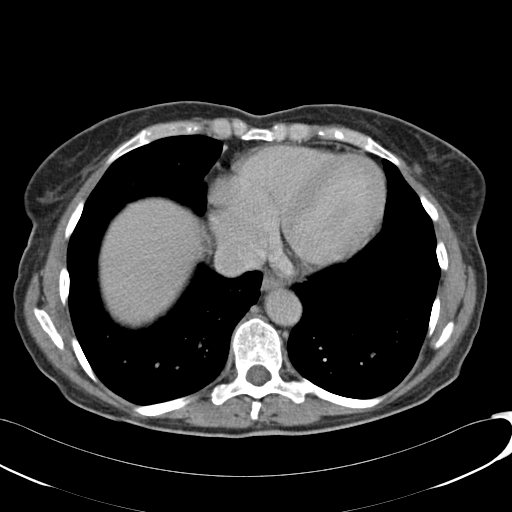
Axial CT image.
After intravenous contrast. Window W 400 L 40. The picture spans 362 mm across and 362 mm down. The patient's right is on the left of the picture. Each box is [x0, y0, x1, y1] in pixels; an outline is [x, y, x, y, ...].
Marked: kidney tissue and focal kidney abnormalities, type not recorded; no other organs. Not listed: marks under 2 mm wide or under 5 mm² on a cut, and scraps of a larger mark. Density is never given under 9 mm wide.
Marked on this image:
The slice lies above the level of the kidneys, by roughly 4 cm; no kidney tissue is cut.